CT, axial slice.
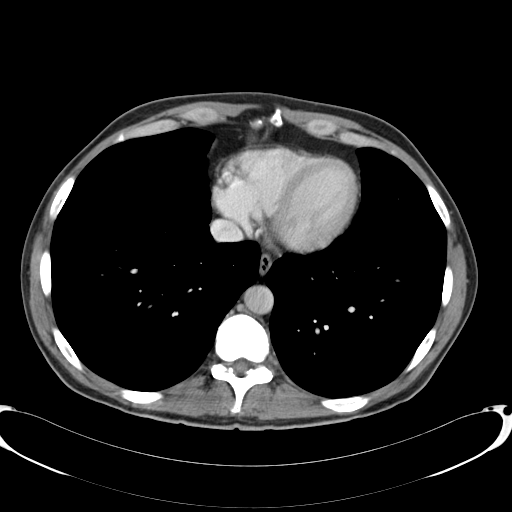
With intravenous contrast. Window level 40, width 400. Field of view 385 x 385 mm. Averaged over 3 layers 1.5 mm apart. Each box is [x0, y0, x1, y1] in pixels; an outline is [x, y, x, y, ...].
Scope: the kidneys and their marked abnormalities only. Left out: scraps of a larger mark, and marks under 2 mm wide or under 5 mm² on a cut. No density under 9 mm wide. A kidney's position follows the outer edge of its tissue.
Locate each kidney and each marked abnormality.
No kidney is on this slice, which lies roughly 8 cm above the level of the kidneys.